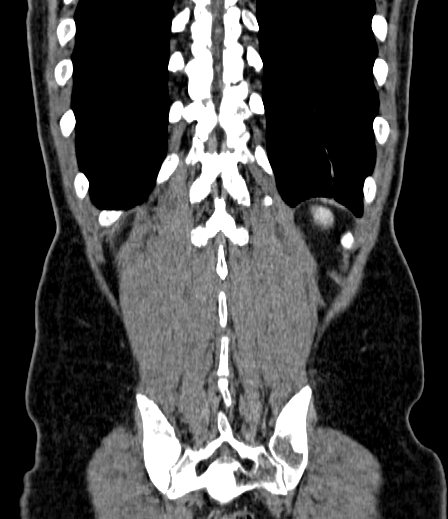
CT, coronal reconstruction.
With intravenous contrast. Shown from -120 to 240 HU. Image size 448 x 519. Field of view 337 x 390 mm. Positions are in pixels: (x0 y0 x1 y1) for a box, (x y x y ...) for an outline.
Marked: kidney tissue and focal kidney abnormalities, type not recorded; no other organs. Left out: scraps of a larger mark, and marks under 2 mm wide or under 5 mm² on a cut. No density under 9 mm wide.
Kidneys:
The right kidney is not seen on this cut. Left kidney tissue: outline (314 205 320 205 333 213 334 216 333 225 319 225 317 223 314 219 313 215 312 206).
No focal abnormality is marked in the left kidney on this image.